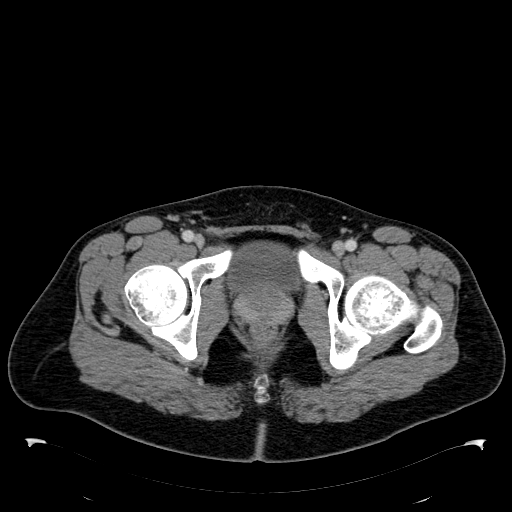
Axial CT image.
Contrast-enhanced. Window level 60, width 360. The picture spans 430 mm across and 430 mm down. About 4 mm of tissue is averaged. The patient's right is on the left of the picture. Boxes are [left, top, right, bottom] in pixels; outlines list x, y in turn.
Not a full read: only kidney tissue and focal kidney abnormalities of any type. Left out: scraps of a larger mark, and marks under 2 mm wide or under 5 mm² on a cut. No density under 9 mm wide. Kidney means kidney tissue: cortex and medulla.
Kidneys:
The slice lies below the level of the kidneys, by about 21 cm; no kidney tissue is cut.